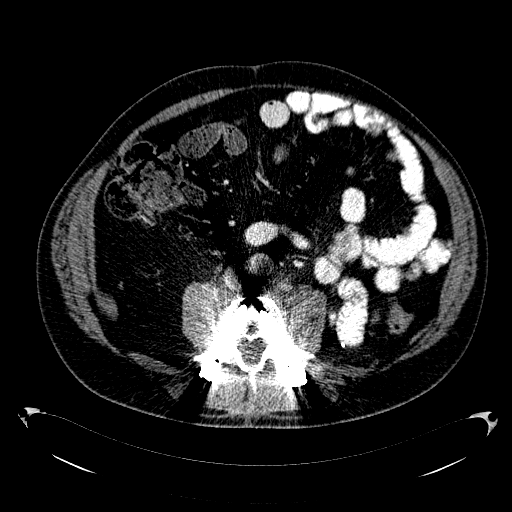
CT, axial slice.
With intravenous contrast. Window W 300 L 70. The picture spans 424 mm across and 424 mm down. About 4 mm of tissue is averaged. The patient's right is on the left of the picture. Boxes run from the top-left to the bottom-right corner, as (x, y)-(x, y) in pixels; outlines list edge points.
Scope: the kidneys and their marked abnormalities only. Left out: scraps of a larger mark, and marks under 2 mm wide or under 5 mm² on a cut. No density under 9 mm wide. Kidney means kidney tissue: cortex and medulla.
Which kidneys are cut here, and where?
The slice lies below the level of the kidney, by less than 3 cm; no kidney tissue is cut.
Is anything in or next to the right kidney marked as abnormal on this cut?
No.
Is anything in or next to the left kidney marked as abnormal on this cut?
No.